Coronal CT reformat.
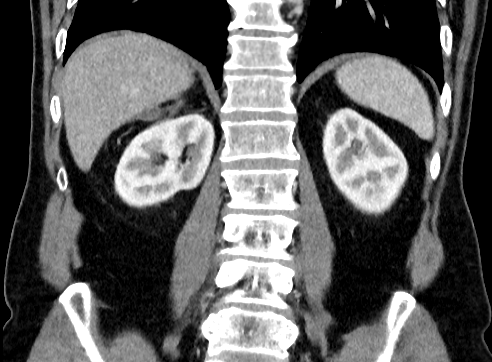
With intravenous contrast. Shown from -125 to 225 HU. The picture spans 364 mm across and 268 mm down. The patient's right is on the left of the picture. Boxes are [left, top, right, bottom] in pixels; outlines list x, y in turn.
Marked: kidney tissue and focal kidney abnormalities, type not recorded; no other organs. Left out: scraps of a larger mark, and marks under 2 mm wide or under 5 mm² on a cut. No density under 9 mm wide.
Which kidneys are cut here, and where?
Right kidney tissue: outline [189, 114, 197, 114, 207, 120, 210, 123, 213, 131, 213, 145, 211, 157, 206, 172, 199, 185, 194, 189, 180, 190, 172, 198, 160, 202, 156, 205, 138, 207, 129, 204, 118, 194, 115, 184, 115, 176, 118, 165, 123, 157, 126, 148, 133, 139, 149, 127]. The left renal parenchyma is at [321, 106, 410, 215].
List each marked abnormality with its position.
- Mass next to the right kidney, at [137, 109, 171, 121]; seen only at its margin on this cut; probably adrenal.
No abnormality is recorded in the left kidney on this cut.